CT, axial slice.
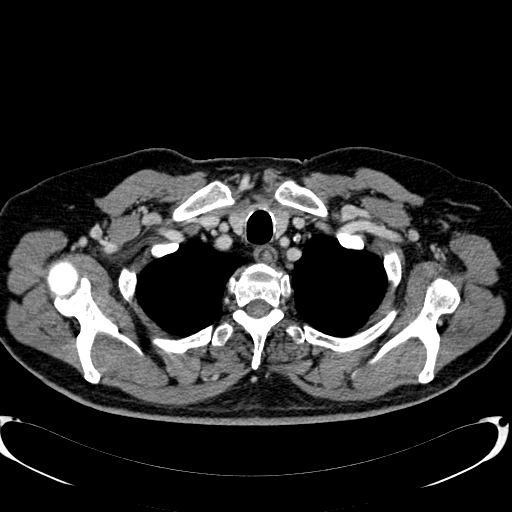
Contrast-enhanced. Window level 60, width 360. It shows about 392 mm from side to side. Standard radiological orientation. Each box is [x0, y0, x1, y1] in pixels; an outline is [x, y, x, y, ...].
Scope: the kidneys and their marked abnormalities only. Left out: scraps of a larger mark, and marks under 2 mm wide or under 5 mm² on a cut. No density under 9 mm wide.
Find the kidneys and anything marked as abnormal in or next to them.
This slice is roughly 25 cm above the level of the kidneys and shows no kidney.